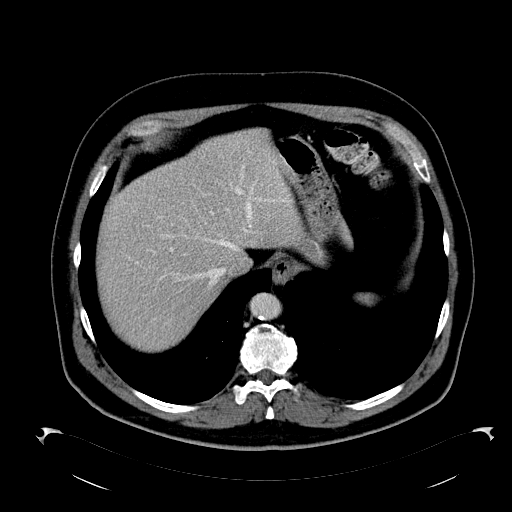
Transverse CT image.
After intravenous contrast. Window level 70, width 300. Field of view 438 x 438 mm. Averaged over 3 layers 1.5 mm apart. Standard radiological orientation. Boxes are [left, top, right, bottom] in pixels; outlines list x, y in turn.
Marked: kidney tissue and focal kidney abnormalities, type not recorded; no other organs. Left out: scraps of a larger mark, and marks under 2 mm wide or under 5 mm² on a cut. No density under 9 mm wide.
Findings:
This slice is about 5 cm above the level of the kidneys and shows no kidney.